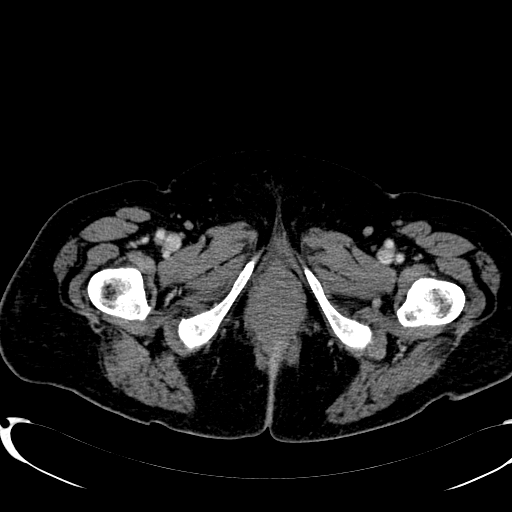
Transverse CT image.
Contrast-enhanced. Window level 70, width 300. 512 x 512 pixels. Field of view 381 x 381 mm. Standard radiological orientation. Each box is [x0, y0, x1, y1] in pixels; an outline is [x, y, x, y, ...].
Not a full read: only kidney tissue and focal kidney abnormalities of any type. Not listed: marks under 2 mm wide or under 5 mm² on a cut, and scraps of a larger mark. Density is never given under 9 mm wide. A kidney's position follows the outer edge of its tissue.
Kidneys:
The slice lies below the level of the kidneys, by about 21 cm; no kidney tissue is cut.